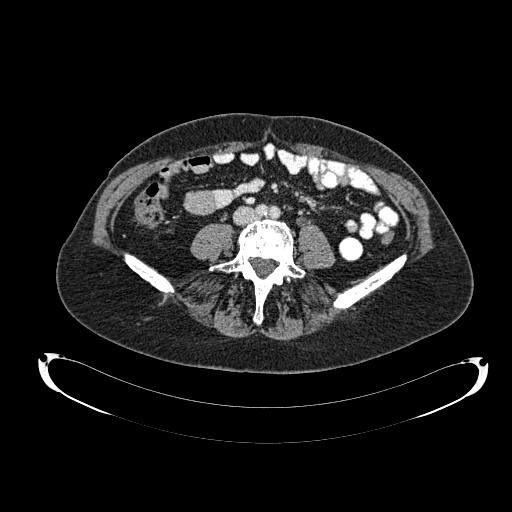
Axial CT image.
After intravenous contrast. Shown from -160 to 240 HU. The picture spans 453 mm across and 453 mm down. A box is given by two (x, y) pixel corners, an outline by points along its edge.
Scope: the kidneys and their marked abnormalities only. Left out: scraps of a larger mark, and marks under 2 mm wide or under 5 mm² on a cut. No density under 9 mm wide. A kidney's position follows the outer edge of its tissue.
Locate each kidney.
No kidney is on this slice, which lies less than 3 cm below the level of the kidneys.
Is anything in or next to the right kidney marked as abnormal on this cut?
No.
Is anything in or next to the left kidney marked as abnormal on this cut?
No.